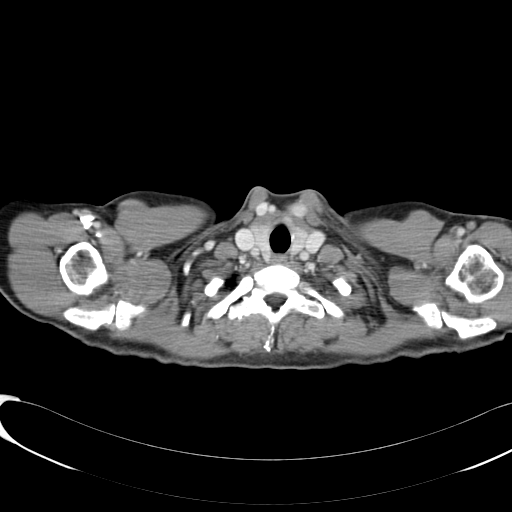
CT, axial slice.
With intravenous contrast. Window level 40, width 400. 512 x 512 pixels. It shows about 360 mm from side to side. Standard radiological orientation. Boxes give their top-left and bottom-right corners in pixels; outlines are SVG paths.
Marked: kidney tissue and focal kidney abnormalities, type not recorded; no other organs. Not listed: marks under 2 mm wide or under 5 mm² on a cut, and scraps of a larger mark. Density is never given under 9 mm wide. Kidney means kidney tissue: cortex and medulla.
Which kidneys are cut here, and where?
The slice lies above the level of the kidneys, by about 25 cm; no kidney tissue is cut.
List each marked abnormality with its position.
None.